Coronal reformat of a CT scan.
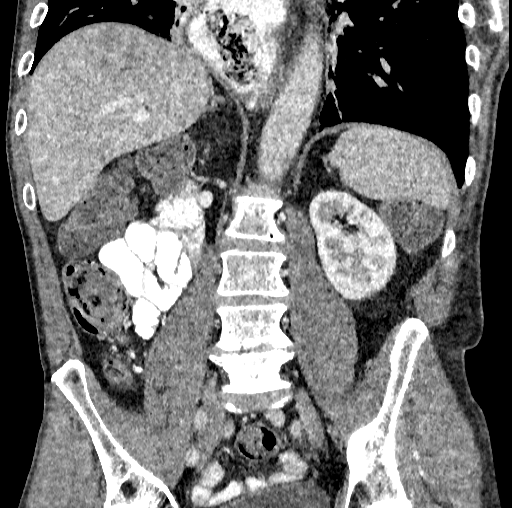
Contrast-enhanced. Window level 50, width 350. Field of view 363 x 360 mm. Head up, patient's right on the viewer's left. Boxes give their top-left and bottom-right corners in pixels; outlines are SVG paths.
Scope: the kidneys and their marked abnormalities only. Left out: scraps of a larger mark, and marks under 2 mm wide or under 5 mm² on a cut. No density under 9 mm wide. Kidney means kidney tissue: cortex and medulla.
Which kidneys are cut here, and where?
The right kidney is not seen on this cut. Left kidney tissue: x1=307 y1=188 x2=398 y2=302.
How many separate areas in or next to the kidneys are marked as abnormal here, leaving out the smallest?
None.
The left kidney shows no marked focal abnormality here.